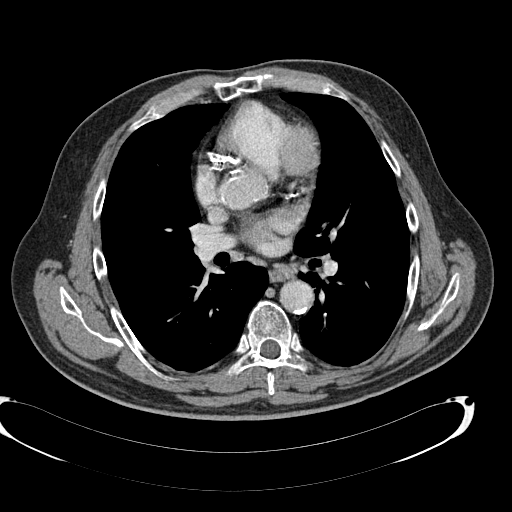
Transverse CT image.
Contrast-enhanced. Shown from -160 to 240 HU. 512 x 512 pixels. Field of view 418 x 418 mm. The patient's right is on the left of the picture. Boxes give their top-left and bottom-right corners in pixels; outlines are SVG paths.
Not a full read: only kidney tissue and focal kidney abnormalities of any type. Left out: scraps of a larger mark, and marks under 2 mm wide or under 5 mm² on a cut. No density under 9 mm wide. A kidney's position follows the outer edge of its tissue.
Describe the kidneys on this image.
No kidney is on this slice, which lies about 15 cm above the level of the kidneys.